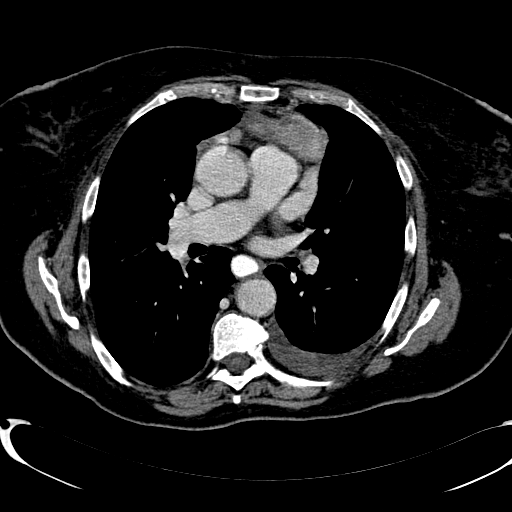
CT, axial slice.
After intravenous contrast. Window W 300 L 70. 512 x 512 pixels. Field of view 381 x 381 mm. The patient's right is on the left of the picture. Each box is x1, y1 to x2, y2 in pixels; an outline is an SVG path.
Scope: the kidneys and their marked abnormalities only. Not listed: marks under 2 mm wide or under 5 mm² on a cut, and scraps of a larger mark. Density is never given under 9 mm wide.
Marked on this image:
The slice lies above the level of the kidneys, by roughly 13 cm; no kidney tissue is cut.